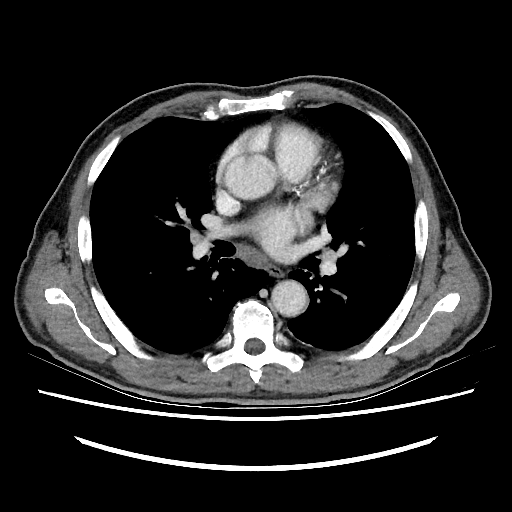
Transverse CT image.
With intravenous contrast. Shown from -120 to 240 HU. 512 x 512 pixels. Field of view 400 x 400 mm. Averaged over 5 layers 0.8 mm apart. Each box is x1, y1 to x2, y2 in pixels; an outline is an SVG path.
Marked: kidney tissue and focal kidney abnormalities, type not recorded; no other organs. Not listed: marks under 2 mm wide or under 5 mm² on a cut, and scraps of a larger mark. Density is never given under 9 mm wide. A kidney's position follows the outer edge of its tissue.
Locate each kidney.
This slice is roughly 11 cm above the level of the kidneys and shows no kidney.
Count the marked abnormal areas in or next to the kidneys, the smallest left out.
None.